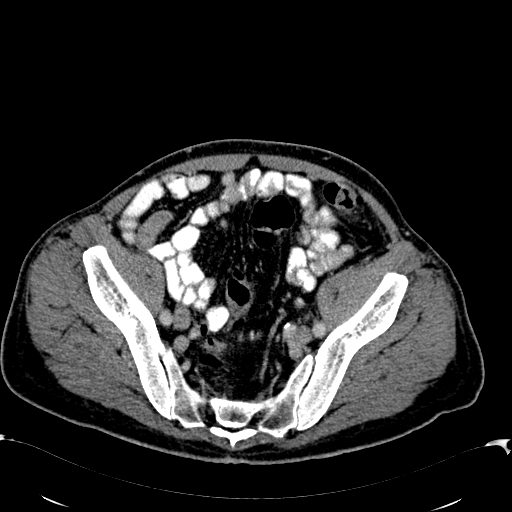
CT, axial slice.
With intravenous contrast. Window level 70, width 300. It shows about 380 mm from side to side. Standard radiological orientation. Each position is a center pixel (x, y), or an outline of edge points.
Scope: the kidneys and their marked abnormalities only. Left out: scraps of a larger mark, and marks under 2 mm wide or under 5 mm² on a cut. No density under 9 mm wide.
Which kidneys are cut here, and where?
No kidney is on this slice, which lies roughly 4 cm below the level of the kidneys.
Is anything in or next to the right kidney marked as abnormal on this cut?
No.
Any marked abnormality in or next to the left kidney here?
No.